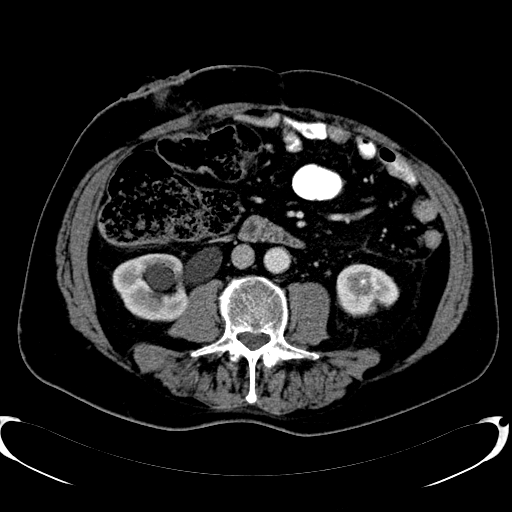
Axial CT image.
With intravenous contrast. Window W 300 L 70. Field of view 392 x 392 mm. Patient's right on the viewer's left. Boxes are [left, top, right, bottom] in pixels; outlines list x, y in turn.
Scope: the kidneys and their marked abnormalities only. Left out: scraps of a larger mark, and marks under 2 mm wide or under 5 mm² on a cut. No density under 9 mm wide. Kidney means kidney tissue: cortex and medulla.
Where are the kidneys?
Right kidney tissue: [112, 252, 189, 322]. Left kidney tissue: [335, 262, 400, 317]; the slice crosses its lower pole.
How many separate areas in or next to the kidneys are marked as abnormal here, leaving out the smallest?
None.
No focal lesion is recorded in either kidney on this cut.